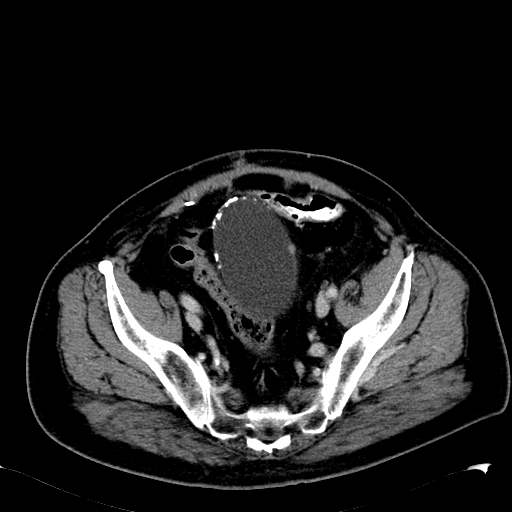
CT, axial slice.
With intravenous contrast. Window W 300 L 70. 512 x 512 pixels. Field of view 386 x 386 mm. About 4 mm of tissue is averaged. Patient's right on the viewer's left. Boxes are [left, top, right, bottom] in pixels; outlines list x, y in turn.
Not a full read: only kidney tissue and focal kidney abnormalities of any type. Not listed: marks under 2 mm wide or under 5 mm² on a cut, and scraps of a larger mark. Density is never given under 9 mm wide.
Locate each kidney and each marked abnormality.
No kidney is on this slice, which lies about 8 cm below the level of the kidney.